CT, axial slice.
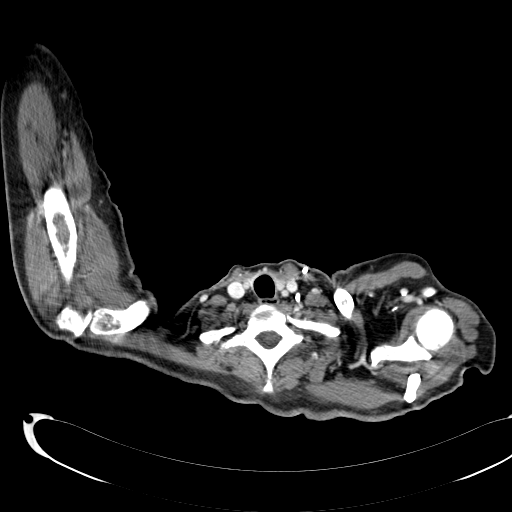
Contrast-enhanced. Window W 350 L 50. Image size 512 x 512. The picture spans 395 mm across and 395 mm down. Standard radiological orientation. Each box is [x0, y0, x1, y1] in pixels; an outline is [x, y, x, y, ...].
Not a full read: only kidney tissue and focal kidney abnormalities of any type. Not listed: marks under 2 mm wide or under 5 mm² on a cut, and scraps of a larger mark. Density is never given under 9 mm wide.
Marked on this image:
The slice lies above the level of the kidneys, by about 22 cm; no kidney tissue is cut.